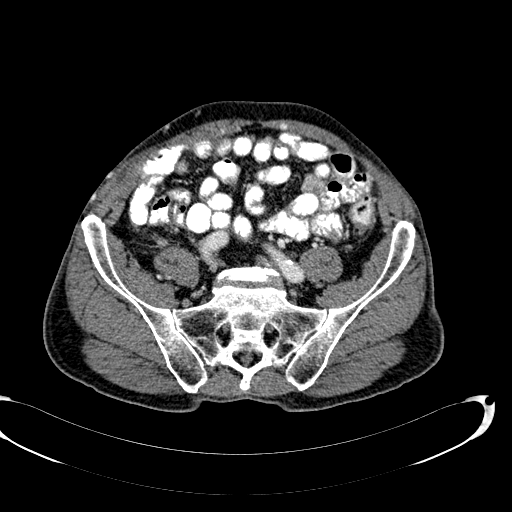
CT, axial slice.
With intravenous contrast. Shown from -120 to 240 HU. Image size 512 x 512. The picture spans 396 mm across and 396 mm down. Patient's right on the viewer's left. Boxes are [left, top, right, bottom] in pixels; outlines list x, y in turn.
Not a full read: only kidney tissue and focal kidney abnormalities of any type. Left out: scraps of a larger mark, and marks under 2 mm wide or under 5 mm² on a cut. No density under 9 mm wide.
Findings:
No kidney is on this slice, which lies about 6 cm below the level of the kidney.